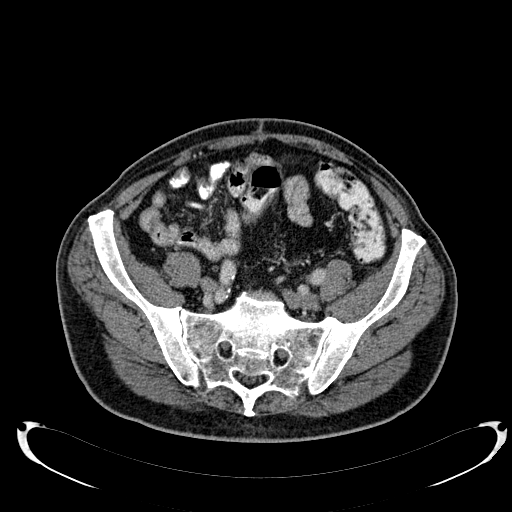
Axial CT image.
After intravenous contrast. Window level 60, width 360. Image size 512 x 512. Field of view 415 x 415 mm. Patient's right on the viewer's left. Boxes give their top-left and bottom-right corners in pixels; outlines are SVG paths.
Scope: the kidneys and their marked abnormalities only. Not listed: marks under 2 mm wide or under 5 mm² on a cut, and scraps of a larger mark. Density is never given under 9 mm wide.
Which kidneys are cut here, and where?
No kidney is on this slice, which lies about 7 cm below the level of the kidneys.
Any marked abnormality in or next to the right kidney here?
No.
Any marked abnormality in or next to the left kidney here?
No.